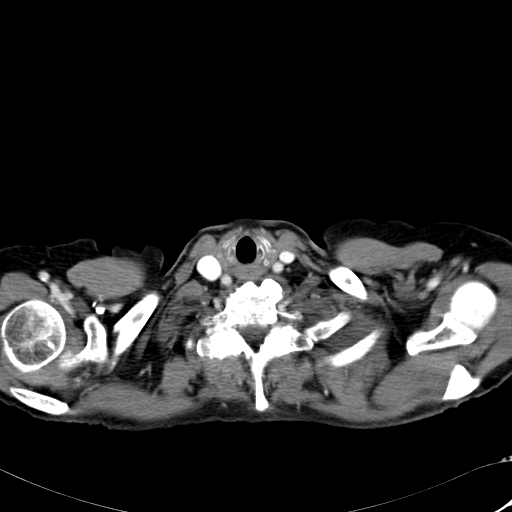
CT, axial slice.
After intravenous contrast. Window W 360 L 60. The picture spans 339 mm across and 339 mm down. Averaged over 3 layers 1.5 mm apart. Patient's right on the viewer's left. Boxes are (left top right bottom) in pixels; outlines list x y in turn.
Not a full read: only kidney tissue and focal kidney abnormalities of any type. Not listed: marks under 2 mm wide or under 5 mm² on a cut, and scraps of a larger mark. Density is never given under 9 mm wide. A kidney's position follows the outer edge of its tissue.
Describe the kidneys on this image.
The slice lies above the level of the kidney, by roughly 27 cm; no kidney tissue is cut.